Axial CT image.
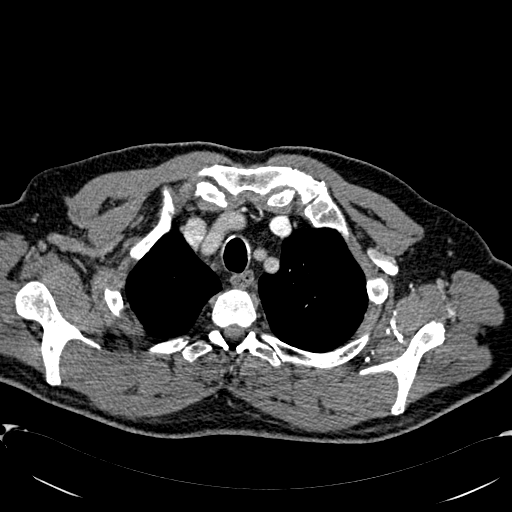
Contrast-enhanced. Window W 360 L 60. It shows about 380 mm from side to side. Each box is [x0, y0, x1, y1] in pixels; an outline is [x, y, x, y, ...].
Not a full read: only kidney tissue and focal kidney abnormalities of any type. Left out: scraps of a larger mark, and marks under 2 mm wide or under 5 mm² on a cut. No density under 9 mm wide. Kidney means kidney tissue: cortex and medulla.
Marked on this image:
No kidney is on this slice, which lies roughly 26 cm above the level of the kidney.